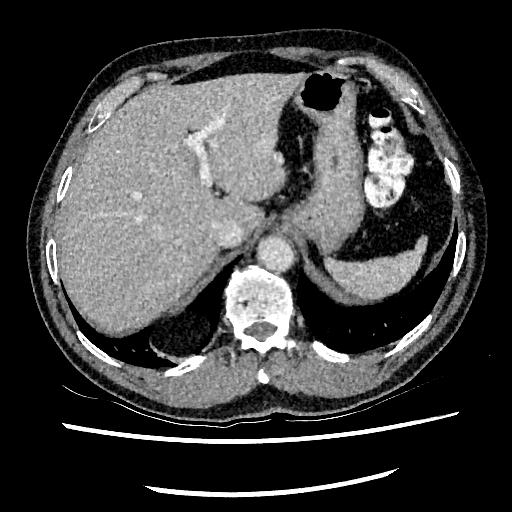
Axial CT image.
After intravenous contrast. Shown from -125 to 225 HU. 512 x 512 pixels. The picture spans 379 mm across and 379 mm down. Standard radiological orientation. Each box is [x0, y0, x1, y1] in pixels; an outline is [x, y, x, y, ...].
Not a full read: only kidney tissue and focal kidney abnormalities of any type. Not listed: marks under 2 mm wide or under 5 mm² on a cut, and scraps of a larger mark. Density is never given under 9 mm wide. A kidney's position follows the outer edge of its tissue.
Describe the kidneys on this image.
No kidney is on this slice, which lies roughly 3 cm above the level of the kidneys.